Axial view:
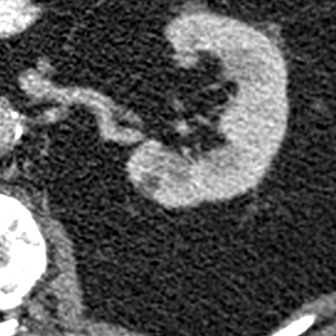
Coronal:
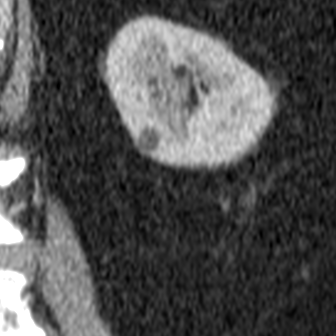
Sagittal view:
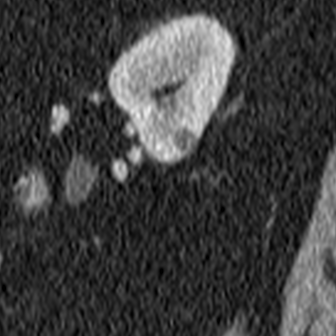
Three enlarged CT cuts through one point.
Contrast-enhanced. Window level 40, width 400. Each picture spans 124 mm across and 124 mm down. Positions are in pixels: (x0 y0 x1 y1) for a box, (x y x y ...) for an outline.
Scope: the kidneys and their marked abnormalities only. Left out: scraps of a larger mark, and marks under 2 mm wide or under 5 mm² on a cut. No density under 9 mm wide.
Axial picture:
Left kidney (129 10 290 208).
Lesion of the left kidney, posteromedial part, 0.9 x 0.7 cm, at (137 171 161 197).
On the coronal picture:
Left kidney tissue: outline (137 16 161 16 178 24 184 24 190 28 196 28 207 33 227 45 232 52 269 82 274 94 274 105 270 117 255 140 255 144 252 149 243 152 236 158 236 161 232 163 218 166 182 167 177 165 165 165 150 157 149 151 152 150 159 142 159 136 153 130 148 128 146 129 136 145 133 144 133 132 125 124 125 117 113 104 113 90 110 75 105 64 107 54 114 43 117 33 130 20).
The left kidney has a lesion of 0.9 x 0.8 cm, medial part, at (135 126 161 154).
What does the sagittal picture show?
Left kidney tissue: in two parts, (20 171 49 206) and outline (177 16 209 16 215 20 219 20 232 33 237 52 226 75 222 92 218 95 216 104 203 123 203 128 198 136 193 138 192 135 184 129 177 130 174 133 173 136 176 145 180 150 187 151 187 154 174 161 162 161 147 153 141 132 135 122 122 110 111 92 109 81 115 67 127 51 150 33 162 27 168 21).
0.9 x 0.8 cm lesion of the left kidney, at (171 126 196 153).
Axial (137 171 161 197), coronal (135 126 161 154) and sagittal (171 126 196 153) show the same lesion: left kidney, 8 x 8 x 9 mm (transverse x AP x craniocaudal).